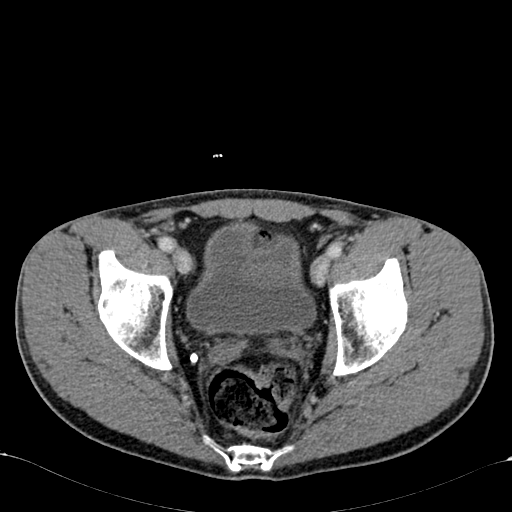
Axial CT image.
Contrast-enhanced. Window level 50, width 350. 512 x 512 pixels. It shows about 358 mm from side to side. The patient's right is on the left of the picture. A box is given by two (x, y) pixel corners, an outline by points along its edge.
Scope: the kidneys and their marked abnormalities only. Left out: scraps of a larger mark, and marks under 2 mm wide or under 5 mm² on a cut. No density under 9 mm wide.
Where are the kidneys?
This slice is about 14 cm below the level of the kidney and shows no kidney.
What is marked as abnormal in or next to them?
None.